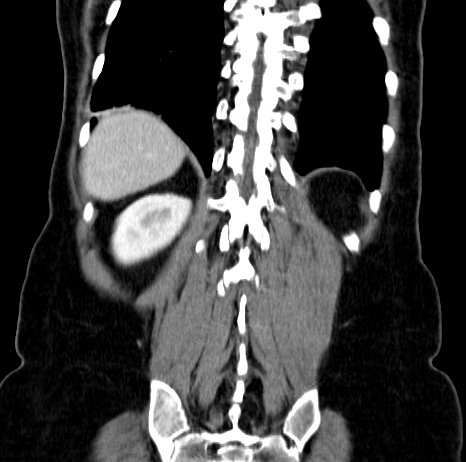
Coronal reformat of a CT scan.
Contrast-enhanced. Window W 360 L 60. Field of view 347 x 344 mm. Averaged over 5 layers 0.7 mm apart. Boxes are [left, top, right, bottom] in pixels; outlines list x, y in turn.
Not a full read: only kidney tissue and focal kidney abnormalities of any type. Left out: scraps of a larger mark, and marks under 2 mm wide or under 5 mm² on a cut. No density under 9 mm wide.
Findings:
Right kidney tissue: outline [150, 194, 184, 197, 188, 199, 190, 202, 189, 213, 180, 230, 173, 239, 164, 247, 137, 261, 132, 263, 124, 263, 117, 258, 112, 246, 112, 238, 115, 232, 118, 219, 124, 212, 124, 210, 132, 205, 134, 202]. No left kidney on this image.
The right kidney shows no marked focal lesion here.